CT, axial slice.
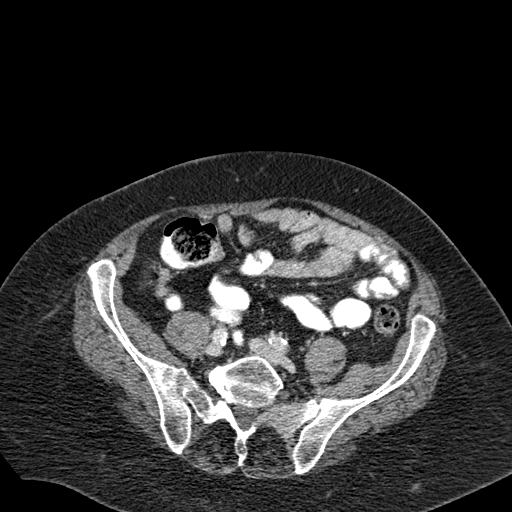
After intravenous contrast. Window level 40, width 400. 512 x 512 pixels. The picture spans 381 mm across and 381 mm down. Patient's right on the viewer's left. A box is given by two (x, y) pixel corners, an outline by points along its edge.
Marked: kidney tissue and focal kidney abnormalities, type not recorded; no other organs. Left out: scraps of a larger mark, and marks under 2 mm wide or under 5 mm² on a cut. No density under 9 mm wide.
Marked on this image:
The slice lies below the level of the kidneys, by roughly 6 cm; no kidney tissue is cut.